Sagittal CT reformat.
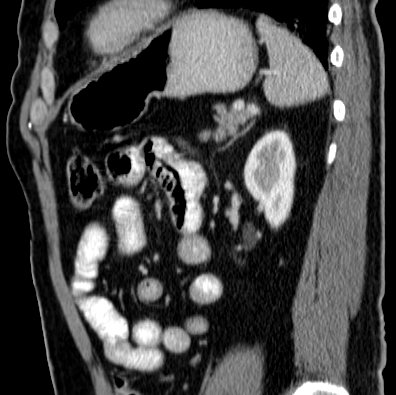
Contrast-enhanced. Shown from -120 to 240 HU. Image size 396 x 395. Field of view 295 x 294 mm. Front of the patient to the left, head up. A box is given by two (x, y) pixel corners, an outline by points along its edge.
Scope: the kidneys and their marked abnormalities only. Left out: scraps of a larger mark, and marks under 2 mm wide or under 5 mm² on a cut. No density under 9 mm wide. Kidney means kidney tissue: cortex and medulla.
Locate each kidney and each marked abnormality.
Left kidney tissue: (242, 127)-(297, 230).
No abnormality is recorded in the left kidney on this cut.